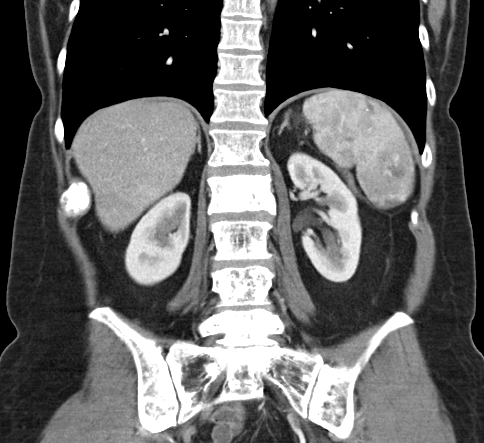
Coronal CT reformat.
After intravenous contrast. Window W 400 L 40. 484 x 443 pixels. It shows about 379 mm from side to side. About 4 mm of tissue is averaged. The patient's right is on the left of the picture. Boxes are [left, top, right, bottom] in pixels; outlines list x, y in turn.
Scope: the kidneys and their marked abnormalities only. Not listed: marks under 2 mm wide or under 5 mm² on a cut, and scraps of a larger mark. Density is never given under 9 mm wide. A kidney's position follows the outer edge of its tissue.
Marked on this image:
The right renal parenchyma is at [124, 190, 192, 285]. The left renal parenchyma is at [286, 152, 364, 284].
No focal abnormality is marked in either kidney on this image.